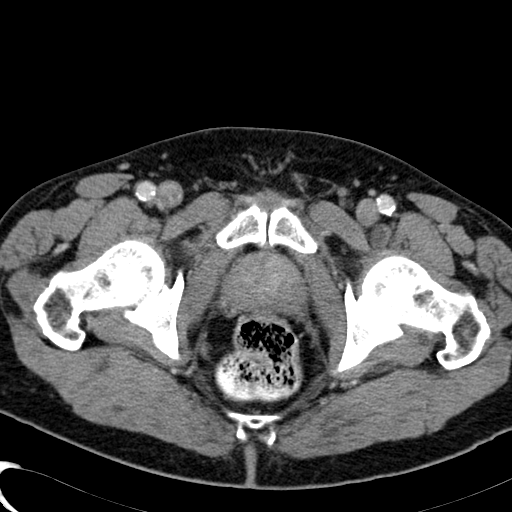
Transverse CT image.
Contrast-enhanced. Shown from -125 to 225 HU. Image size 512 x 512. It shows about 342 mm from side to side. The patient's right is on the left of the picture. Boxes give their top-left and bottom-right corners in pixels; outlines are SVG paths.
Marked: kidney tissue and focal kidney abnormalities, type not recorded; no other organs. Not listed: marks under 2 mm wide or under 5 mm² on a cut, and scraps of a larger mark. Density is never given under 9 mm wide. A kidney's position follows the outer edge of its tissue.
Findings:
No kidney is on this slice, which lies roughly 16 cm below the level of the kidneys.